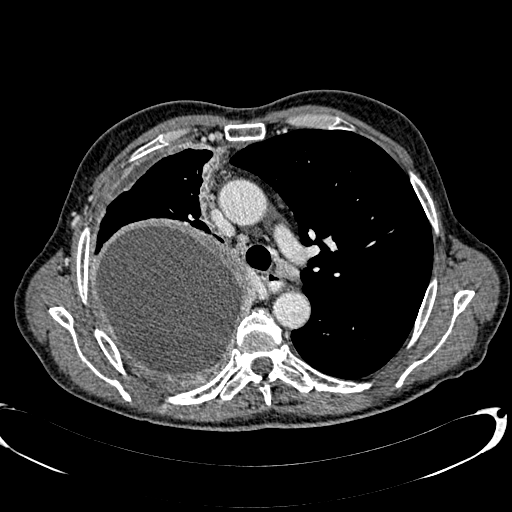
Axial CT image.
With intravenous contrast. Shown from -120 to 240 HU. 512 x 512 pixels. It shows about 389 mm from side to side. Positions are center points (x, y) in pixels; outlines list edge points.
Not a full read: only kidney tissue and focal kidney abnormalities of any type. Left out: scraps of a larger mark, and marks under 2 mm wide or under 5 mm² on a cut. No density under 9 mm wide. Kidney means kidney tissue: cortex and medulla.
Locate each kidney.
This slice is roughly 18 cm above the level of the kidney and shows no kidney.
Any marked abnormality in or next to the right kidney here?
No.
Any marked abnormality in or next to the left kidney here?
No.